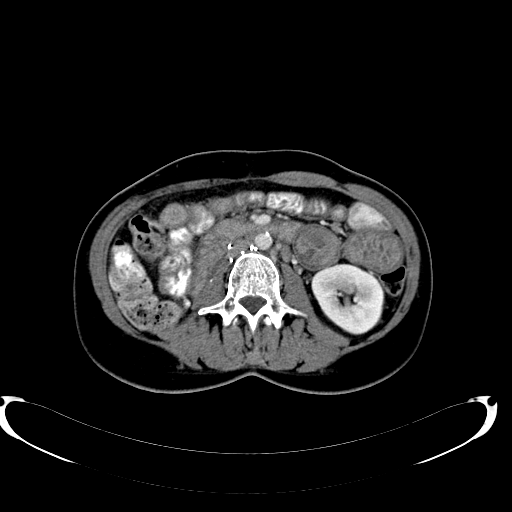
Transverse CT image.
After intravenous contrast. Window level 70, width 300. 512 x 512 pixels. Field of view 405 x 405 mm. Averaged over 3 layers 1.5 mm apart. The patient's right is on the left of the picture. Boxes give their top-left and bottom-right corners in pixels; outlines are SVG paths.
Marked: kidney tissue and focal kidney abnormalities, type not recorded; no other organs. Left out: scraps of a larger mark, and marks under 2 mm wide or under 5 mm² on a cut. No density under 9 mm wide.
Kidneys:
The right kidney is absent. Left kidney x1=310 y1=263 x2=385 y2=336, at the level of its lower third.
The left kidney shows no marked focal lesion here.